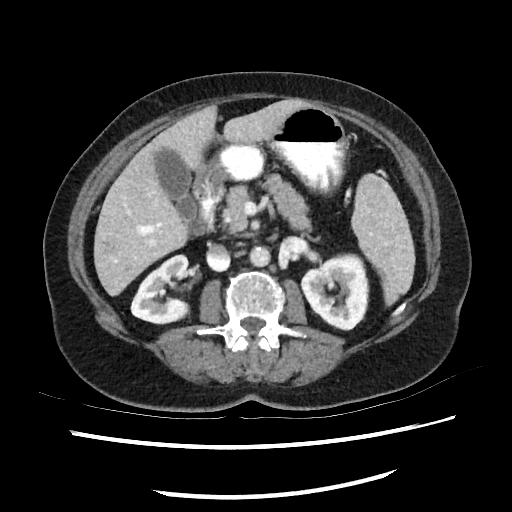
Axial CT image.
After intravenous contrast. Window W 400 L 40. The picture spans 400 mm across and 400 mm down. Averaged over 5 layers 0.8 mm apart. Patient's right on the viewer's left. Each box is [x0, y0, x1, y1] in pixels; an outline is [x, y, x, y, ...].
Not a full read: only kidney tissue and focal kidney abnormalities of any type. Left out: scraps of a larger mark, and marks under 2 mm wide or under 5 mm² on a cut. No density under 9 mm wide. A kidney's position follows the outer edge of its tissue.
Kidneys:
Right kidney [129, 253, 191, 326]. Left kidney tissue: [300, 254, 370, 332].
No focal abnormality is marked in either kidney on this image.